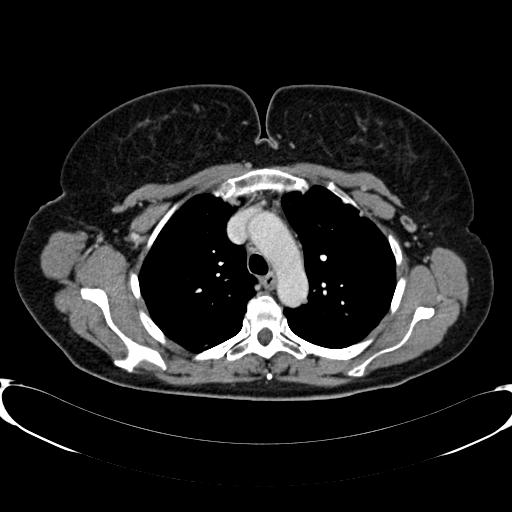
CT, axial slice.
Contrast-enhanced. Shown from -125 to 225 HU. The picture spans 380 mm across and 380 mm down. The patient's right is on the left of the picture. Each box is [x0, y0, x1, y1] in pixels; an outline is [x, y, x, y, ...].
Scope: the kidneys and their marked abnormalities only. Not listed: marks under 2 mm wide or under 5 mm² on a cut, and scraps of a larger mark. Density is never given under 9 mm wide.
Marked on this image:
The slice lies above the level of the kidneys, by about 15 cm; no kidney tissue is cut.